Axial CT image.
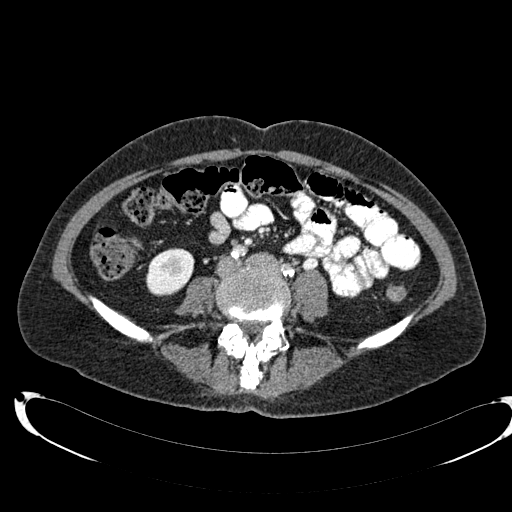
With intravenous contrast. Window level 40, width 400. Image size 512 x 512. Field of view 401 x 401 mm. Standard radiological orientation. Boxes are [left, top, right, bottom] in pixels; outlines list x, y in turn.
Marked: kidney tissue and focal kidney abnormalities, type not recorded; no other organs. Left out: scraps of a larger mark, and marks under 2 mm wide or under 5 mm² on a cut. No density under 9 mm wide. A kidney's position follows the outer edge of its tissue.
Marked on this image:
Right kidney tissue: [146, 247, 196, 296], at the level of its lower pole. No left kidney on this image.
No focal abnormality is recorded in the right kidney on this cut.